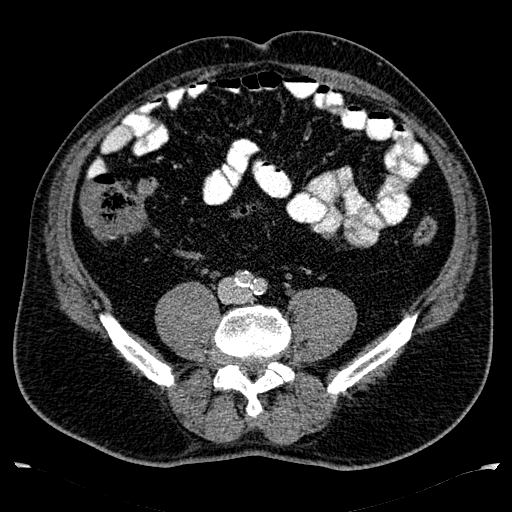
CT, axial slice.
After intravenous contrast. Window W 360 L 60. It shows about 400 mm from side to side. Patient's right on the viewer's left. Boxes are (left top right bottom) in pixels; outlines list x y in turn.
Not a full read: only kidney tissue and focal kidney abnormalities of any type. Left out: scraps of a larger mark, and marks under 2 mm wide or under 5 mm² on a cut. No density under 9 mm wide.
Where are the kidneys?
The slice lies below the level of the kidneys, by about 4 cm; no kidney tissue is cut.
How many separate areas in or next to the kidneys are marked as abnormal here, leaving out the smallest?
None.